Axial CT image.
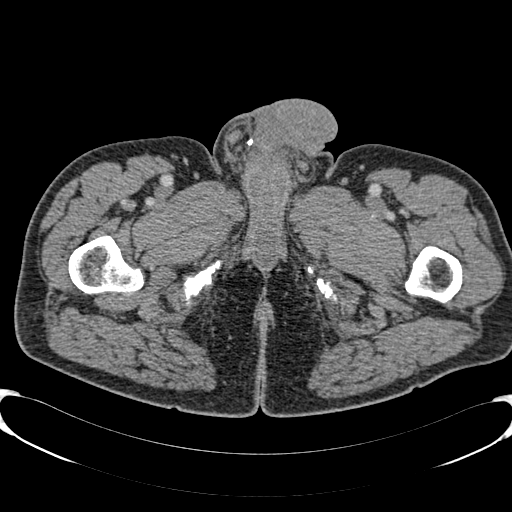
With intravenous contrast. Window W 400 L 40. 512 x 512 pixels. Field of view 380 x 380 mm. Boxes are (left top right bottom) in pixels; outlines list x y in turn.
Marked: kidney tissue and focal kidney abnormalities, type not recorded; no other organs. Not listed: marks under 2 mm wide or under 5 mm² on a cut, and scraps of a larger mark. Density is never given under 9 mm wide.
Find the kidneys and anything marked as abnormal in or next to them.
This slice is roughly 24 cm below the level of the kidneys and shows no kidney.